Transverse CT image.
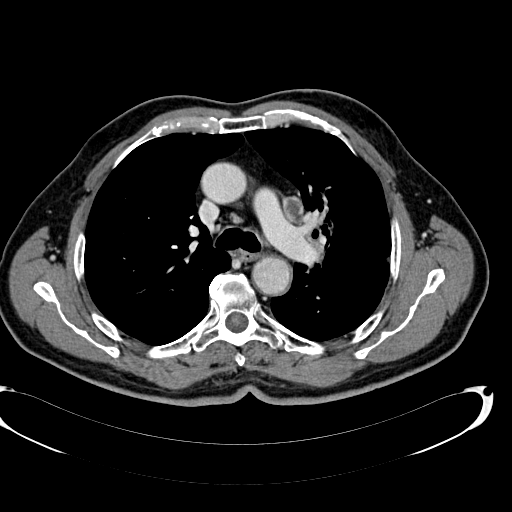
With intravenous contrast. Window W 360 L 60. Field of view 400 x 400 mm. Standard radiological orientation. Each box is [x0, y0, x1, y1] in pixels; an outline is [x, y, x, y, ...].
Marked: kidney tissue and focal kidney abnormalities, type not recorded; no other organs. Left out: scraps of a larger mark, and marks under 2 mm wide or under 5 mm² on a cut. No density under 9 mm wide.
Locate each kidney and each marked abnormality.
This slice is roughly 19 cm above the level of the kidney and shows no kidney.